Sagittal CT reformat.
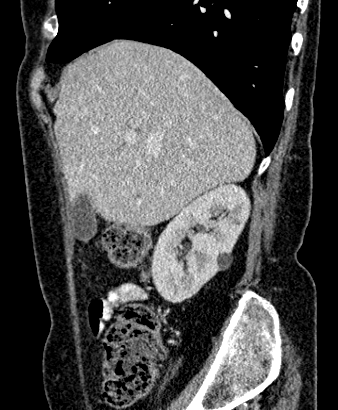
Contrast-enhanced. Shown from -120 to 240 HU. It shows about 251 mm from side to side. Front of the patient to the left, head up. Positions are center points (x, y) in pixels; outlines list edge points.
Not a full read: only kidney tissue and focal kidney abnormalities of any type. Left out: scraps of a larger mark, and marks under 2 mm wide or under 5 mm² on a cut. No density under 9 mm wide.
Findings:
Right kidney tissue: outline (225, 185) (240, 186) (248, 195) (251, 204) (251, 210) (247, 222) (240, 232) (239, 238) (235, 243) (232, 252) (223, 253) (218, 256) (217, 263) (219, 270) (213, 277) (190, 298) (177, 304) (169, 302) (160, 295) (156, 288) (154, 278) (152, 276) (152, 259) (160, 235) (167, 225) (187, 205) (198, 197) (206, 194) (213, 189).
| Finding | Site and notes | Size | Density | Location |
|---|---|---|---|---|
| focal abnormality, right kidney | posterior mid portion | 1.5 x 1.2 cm | about 15 HU inside, near water density | center (224, 262) |
| focal abnormality, right kidney | seen only at its margin on this cut | - | - | center (236, 222) |